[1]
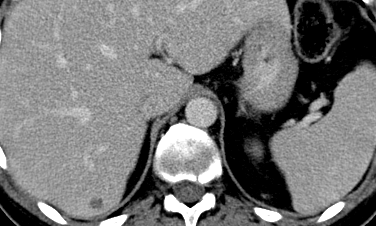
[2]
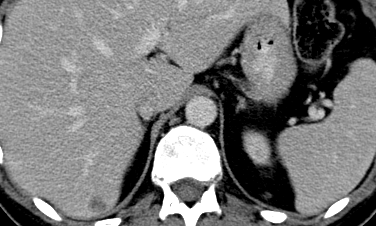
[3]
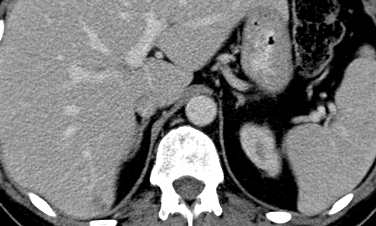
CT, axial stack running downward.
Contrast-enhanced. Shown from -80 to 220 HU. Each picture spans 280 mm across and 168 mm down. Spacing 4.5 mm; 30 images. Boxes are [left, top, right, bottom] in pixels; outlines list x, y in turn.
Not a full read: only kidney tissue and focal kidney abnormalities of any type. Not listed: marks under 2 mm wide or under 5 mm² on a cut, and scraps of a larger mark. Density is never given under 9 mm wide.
The left kidney comes into view on image 1. On image 2, left kidney [240, 128, 274, 168]. No focal abnormality is marked on images 1 to 3.
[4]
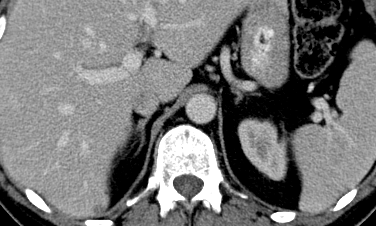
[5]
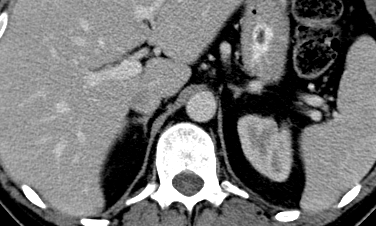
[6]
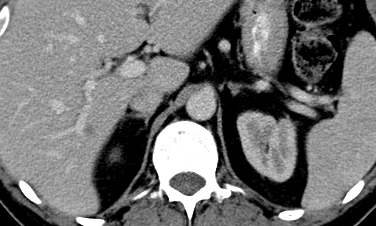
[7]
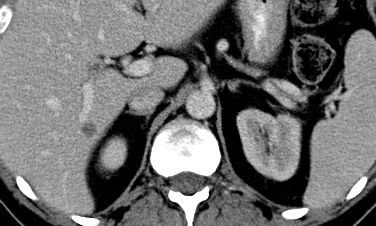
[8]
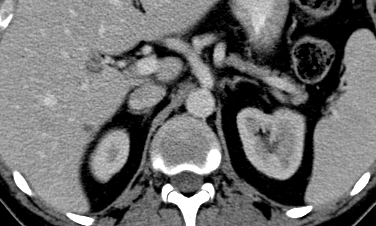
The right kidney comes into view on image 6. Image 8: right kidney [87, 126, 131, 183] and left kidney [234, 106, 308, 182]. No focal abnormality is marked on images 4 to 8.
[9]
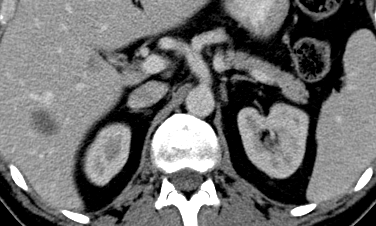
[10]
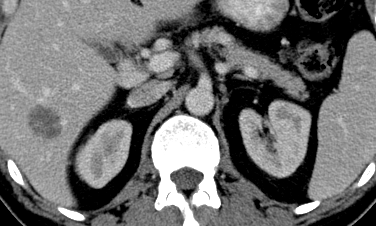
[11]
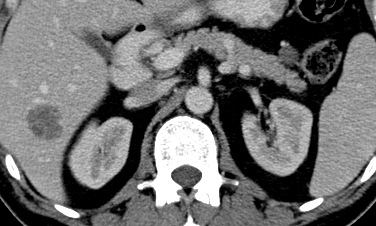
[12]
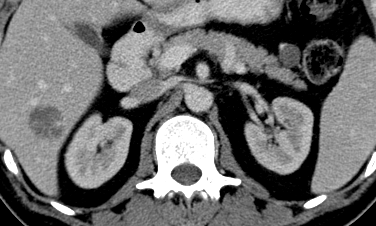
Image 11: right kidney [68, 116, 135, 191] and left kidney [240, 97, 315, 177]. Images 9 to 12: no focal abnormality recorded.
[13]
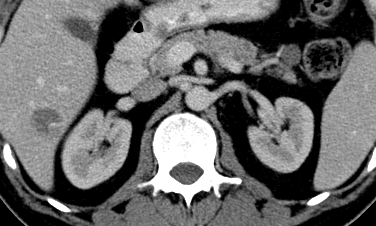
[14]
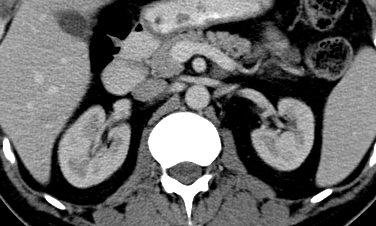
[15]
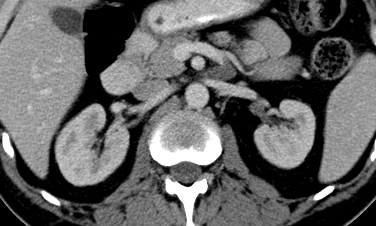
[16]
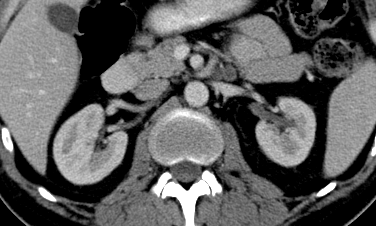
Image 14: right kidney [58, 104, 133, 190] and left kidney [250, 95, 317, 172]. Images 13 to 16: no focal abnormality recorded.
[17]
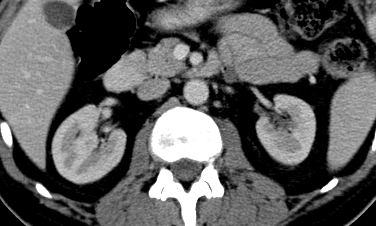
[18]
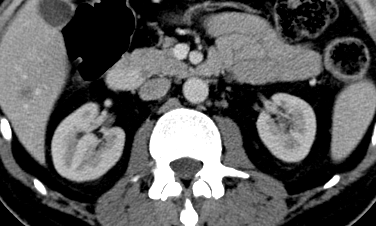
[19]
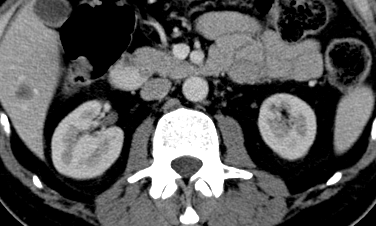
On image 17, right kidney [50, 102, 128, 186] and left kidney [254, 93, 318, 167]. No focal abnormality is marked on images 17 to 19.
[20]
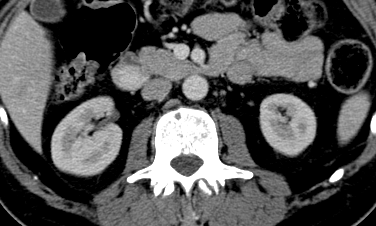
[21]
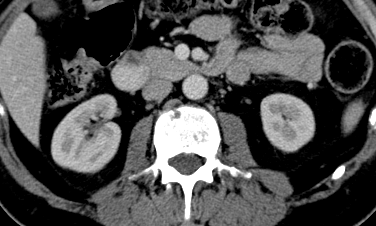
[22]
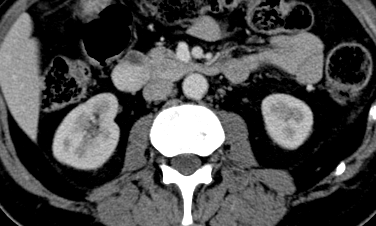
On image 20, right kidney [49, 96, 124, 177] and left kidney [258, 92, 319, 157]. No focal abnormality is marked on images 20 to 22.
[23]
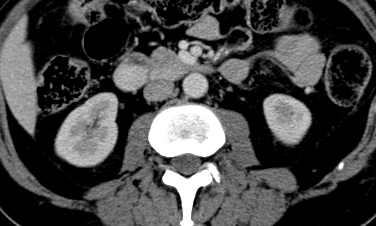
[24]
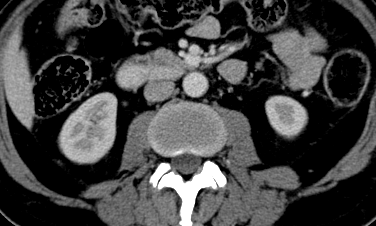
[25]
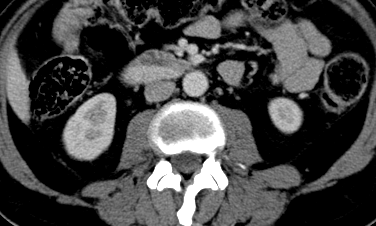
On image 24, right kidney [58, 90, 120, 165] and left kidney [263, 94, 309, 140]. No focal abnormality is marked on images 23 to 25.
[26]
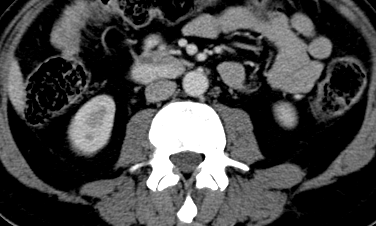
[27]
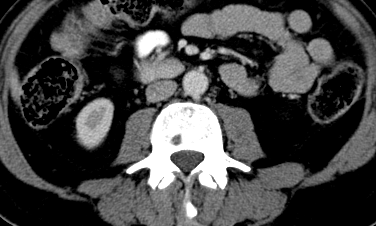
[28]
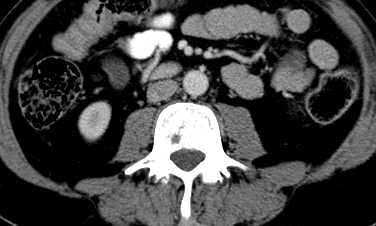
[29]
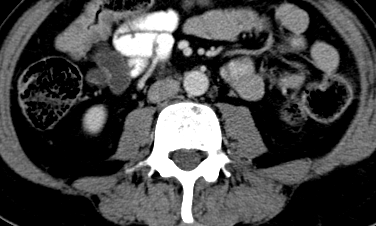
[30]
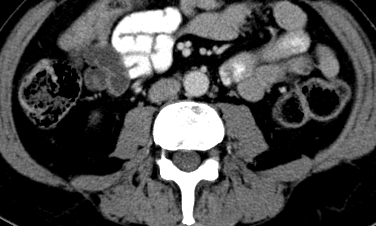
No focal abnormality is marked on images 26 to 30. The left kidney ends on image 26. The right kidney ends on image 29.
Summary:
The right kidney measures about 11.5 cm from pole to pole (tissue volume about 160 mL), with no marked focal abnormalities.
Left kidney: about 12.5 cm long, about 160 mL of kidney tissue, no marked focal abnormalities.